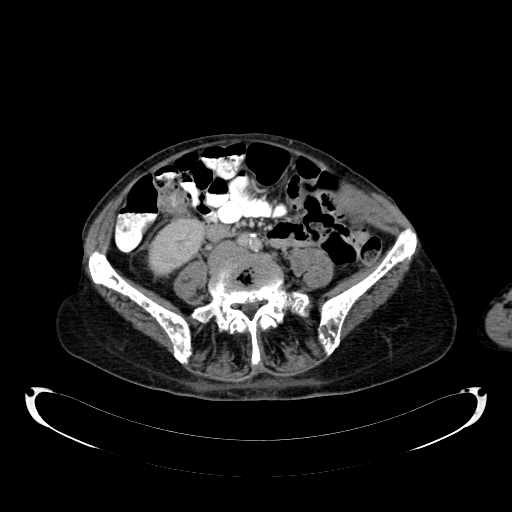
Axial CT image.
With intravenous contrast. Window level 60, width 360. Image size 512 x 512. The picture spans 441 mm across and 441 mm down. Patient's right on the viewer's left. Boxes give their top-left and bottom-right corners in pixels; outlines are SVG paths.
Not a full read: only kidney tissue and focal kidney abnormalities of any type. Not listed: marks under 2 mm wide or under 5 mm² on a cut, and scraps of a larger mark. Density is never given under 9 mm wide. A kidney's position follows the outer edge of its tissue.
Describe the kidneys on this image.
Right kidney x1=147 y1=216 x2=206 y2=278. No left kidney on this image.
No focal abnormality is marked in the right kidney on this image.